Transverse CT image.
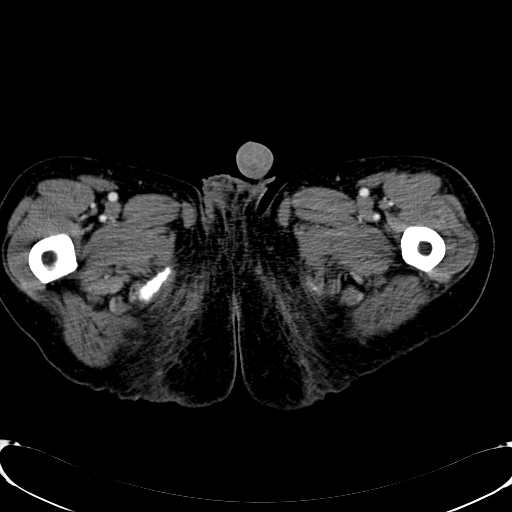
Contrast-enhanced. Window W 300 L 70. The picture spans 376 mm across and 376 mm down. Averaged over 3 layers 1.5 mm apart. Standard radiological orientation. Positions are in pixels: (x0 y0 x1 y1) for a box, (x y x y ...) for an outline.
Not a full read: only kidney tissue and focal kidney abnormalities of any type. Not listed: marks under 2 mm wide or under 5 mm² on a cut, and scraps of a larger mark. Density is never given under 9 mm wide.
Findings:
This slice is about 24 cm below the level of the kidneys and shows no kidney.